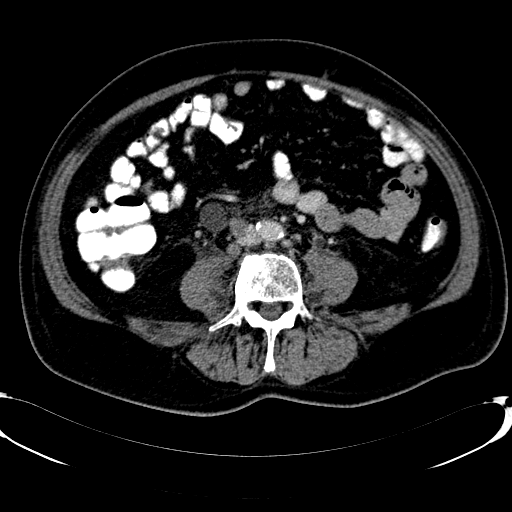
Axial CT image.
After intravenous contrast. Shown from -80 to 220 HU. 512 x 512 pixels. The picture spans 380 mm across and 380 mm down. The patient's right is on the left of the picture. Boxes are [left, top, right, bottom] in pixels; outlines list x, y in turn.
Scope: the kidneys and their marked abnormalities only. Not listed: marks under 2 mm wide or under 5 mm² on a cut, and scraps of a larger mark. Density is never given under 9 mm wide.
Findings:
No kidney is on this slice, which lies less than 3 cm below the level of the kidneys.